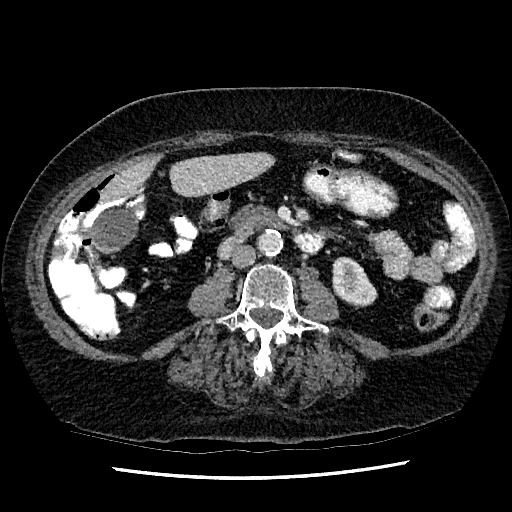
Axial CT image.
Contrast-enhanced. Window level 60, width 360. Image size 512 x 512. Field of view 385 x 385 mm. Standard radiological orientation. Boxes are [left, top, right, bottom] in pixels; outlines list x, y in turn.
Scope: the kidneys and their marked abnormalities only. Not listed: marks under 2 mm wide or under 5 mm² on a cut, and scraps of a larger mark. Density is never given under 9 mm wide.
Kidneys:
This cut lies at the very end of the right kidney. Left kidney tissue: [331, 256, 379, 308]; the slice crosses its lower third.
The left kidney shows no marked focal abnormality here.